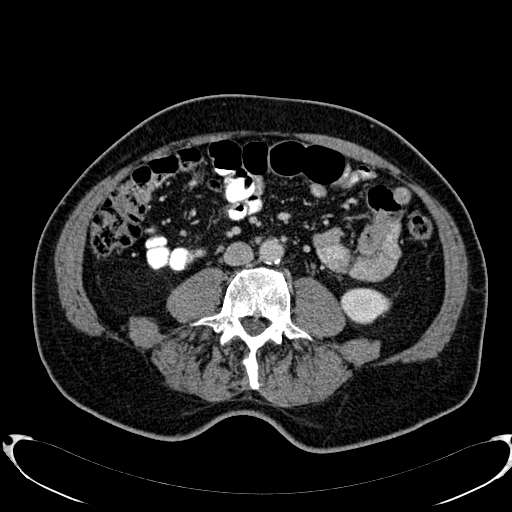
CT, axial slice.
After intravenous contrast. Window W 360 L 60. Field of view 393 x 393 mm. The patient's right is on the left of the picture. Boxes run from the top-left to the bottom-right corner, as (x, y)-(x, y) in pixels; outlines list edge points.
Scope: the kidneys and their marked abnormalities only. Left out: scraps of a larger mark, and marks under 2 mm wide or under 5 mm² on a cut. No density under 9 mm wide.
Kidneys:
The right kidney ends at about this level. Left kidney (339, 286)-(393, 325), at the level of its lower pole.
The left kidney shows no marked focal abnormality here.